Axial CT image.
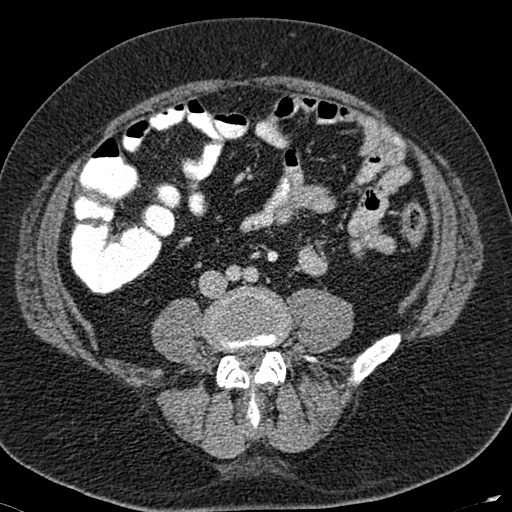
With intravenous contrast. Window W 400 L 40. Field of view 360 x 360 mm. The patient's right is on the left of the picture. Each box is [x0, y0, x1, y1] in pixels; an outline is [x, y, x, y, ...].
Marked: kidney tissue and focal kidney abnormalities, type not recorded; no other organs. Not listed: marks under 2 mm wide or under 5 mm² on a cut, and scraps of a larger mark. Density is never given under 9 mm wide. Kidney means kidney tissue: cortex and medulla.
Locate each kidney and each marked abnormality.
No kidney is on this slice, which lies about 3 cm below the level of the kidneys.